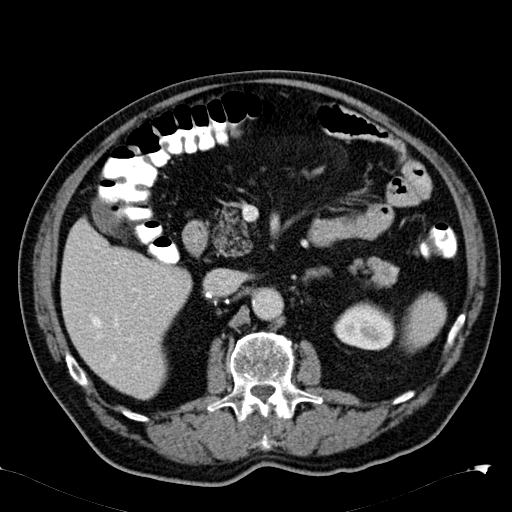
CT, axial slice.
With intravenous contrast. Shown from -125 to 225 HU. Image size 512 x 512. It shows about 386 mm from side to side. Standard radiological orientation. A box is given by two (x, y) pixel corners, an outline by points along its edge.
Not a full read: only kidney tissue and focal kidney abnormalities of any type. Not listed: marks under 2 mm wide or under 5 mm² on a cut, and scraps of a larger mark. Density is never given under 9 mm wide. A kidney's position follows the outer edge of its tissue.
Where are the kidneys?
No right kidney on this image. Left kidney (334, 302)-(396, 352), at the level of its upper third.
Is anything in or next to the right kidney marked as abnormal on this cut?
No.
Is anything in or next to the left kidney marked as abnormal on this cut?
No. No focal abnormality is marked in the left kidney on this image.